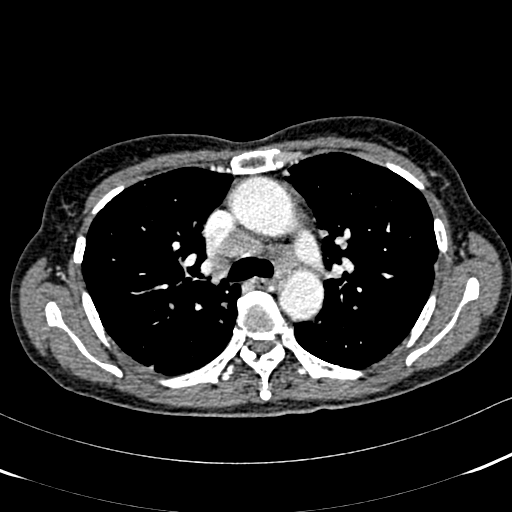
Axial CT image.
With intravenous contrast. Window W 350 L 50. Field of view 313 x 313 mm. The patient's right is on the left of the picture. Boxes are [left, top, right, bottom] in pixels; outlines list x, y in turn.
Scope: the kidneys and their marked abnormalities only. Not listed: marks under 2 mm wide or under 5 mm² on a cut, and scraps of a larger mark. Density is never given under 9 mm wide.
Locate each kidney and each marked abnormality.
The slice lies above the level of the kidneys, by about 14 cm; no kidney tissue is cut.